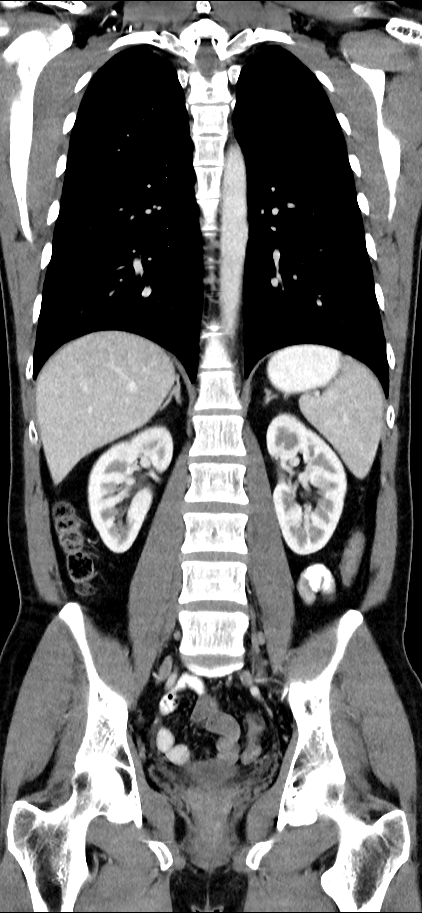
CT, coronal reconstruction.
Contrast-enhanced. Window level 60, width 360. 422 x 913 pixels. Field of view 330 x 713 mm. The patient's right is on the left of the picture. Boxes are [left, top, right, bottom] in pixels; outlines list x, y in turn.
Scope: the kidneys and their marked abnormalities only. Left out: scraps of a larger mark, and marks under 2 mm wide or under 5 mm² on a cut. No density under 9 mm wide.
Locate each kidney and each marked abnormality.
The right renal parenchyma is at [86, 424, 175, 556]. The left renal parenchyma is at [264, 412, 348, 557].
No focal abnormality is marked in either kidney on this image.